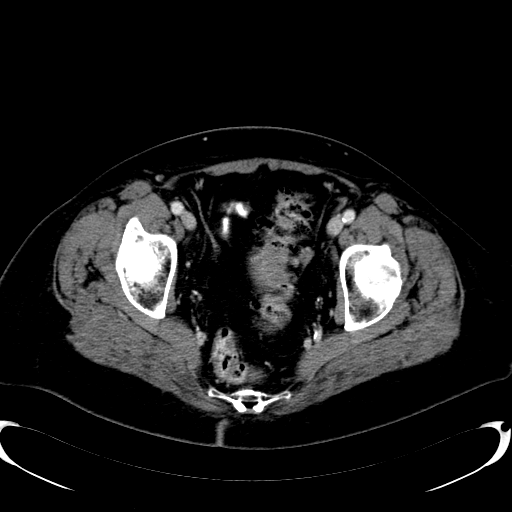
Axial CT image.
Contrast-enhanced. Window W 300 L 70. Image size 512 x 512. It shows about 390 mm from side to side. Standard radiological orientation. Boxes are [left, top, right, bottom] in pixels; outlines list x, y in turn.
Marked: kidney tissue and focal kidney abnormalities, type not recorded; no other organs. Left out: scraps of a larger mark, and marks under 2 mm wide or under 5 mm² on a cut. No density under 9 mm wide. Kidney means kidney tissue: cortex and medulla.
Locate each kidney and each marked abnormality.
No kidney is on this slice, which lies about 14 cm below the level of the kidney.